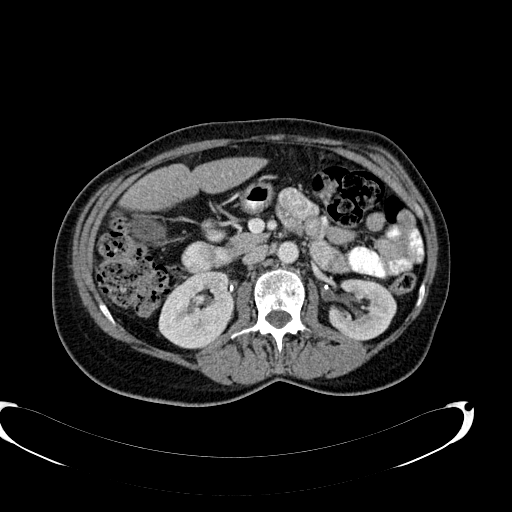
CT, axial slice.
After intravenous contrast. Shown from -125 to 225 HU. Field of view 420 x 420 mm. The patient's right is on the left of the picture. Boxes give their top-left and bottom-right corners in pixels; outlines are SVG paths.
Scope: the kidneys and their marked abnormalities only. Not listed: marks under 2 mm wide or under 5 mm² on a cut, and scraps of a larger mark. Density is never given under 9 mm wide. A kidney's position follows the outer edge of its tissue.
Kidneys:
The right renal parenchyma is at x1=157 y1=270 x2=235 y2=350. Left kidney tissue: x1=327 y1=278 x2=398 y2=343, at the level of its interpolar region.
No focal abnormality is marked in either kidney on this image.